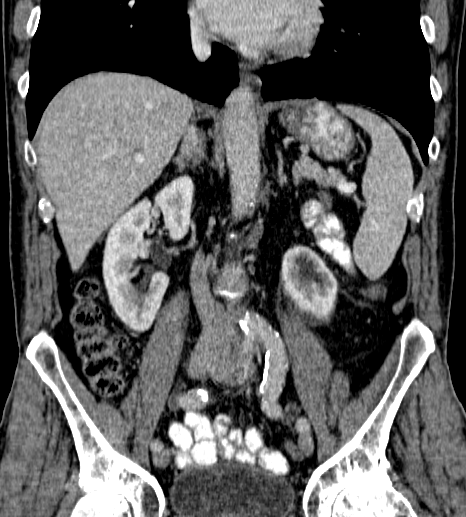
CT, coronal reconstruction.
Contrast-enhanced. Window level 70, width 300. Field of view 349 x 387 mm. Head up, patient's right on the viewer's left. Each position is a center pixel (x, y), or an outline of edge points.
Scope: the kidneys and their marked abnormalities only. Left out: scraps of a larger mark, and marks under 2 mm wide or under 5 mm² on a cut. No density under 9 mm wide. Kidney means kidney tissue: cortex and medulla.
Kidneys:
Right kidney tissue: outline (183, 176) (189, 177) (193, 183) (193, 202) (191, 204) (191, 223) (189, 230) (180, 241) (174, 241) (170, 238) (169, 232) (166, 230) (162, 214) (161, 213) (158, 218) (153, 217) (150, 222) (150, 226) (143, 234) (143, 240) (146, 243) (146, 248) (142, 252) (142, 254) (135, 260) (135, 263) (132, 266) (132, 269) (135, 271) (135, 275) (131, 280) (131, 284) (140, 295) (141, 295) (148, 288) (150, 285) (151, 275) (154, 273) (164, 273) (167, 275) (169, 279) (166, 290) (164, 292) (162, 302) (160, 304) (159, 311) (156, 314) (151, 326) (142, 333) (135, 333) (129, 329) (126, 324) (115, 313) (114, 308) (111, 305) (110, 298) (108, 296) (103, 275) (104, 249) (106, 247) (107, 235) (116, 221) (132, 207) (143, 199) (148, 199) (153, 202) (155, 195) (163, 187) (175, 179). Left kidney tissue: outline (295, 245) (310, 247) (314, 251) (316, 251) (324, 259) (336, 279) (337, 289) (336, 297) (334, 300) (336, 306) (331, 310) (329, 317) (323, 323) (315, 323) (308, 319) (304, 319) (292, 303) (282, 283) (281, 269) (283, 255) (290, 247) (293, 247).
No focal abnormality is marked in the left kidney on this image.